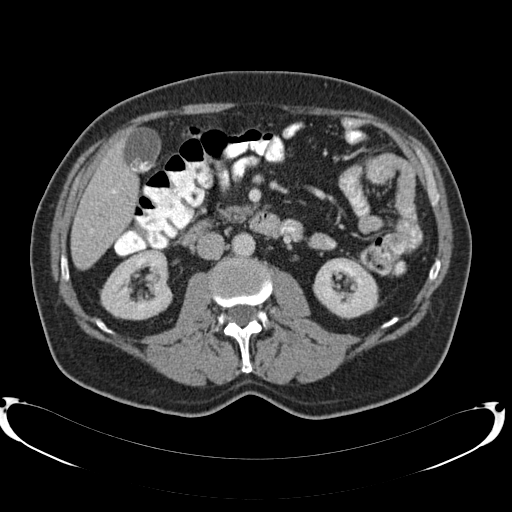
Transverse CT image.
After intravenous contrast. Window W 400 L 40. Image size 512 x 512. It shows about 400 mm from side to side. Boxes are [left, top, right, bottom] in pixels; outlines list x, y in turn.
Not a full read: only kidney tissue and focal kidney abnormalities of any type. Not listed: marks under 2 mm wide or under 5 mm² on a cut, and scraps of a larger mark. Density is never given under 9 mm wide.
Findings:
Right kidney [99, 248, 173, 322]. Left kidney tissue: [311, 257, 380, 320].
No focal lesion is recorded in either kidney on this cut.